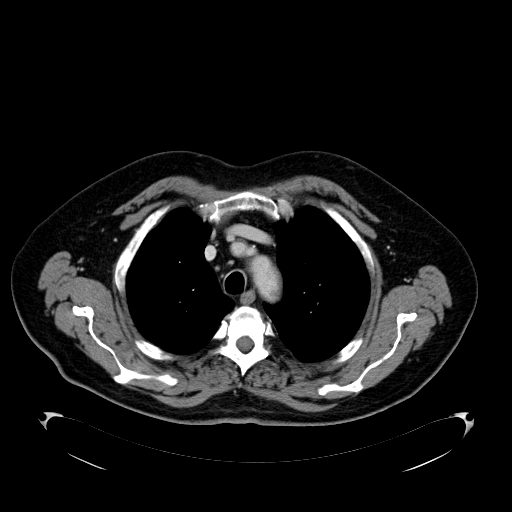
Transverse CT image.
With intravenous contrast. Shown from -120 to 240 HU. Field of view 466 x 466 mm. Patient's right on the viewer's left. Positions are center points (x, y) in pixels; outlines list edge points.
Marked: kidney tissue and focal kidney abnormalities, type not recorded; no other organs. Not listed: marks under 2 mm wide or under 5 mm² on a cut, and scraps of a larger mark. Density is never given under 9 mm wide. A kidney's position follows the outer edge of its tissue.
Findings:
No kidney is on this slice, which lies about 25 cm above the level of the kidneys.